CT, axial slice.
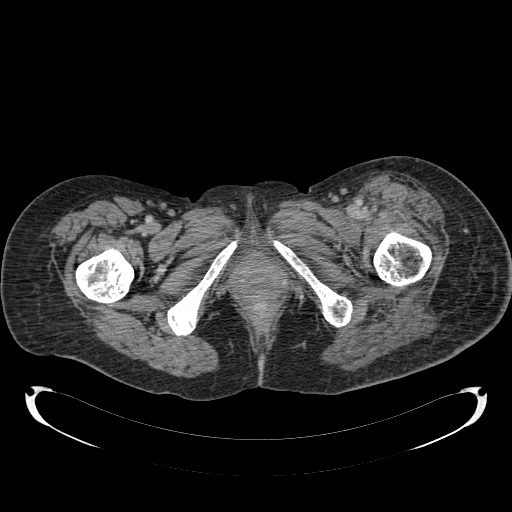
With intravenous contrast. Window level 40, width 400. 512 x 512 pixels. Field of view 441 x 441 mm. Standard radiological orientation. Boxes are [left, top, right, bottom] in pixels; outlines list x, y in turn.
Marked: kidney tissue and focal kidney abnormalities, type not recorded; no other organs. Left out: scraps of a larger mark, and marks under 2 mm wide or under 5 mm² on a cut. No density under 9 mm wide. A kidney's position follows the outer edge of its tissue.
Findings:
This slice is about 16 cm below the level of the kidneys and shows no kidney.